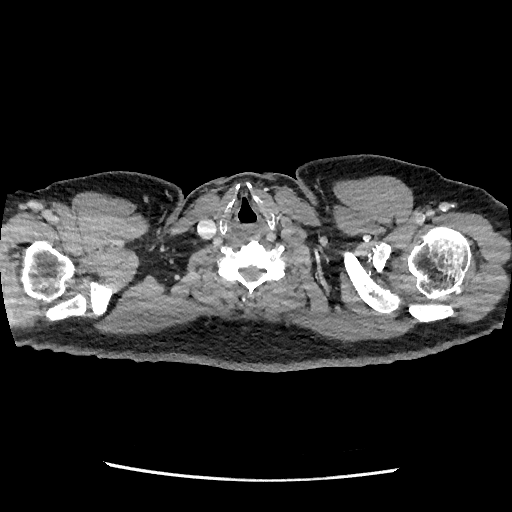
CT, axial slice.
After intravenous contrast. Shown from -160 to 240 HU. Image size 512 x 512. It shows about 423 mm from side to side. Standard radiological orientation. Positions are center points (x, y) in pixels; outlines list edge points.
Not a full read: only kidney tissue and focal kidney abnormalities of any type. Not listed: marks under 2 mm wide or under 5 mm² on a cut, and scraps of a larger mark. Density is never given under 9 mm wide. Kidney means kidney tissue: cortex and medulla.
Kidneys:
This slice is roughly 30 cm above the level of the kidneys and shows no kidney.